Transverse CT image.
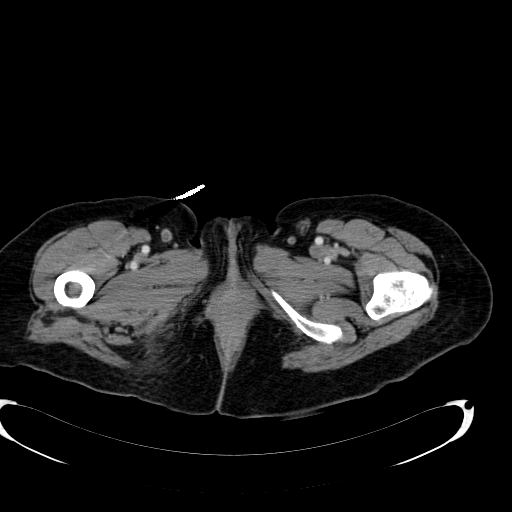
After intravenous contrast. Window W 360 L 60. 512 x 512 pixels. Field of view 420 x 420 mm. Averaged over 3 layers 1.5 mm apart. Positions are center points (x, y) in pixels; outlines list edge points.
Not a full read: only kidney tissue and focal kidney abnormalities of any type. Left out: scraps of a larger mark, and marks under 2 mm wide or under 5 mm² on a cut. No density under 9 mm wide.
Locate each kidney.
No kidney is on this slice, which lies about 25 cm below the level of the kidneys.
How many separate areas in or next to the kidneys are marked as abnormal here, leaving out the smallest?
None.